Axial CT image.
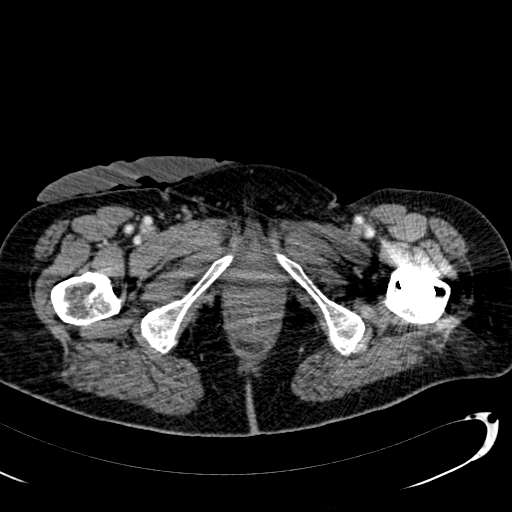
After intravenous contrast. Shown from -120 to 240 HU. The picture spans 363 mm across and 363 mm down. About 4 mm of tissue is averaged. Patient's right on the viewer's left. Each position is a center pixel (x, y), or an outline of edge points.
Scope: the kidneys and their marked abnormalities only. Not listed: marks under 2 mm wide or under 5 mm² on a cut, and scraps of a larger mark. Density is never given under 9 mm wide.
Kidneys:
This slice is about 18 cm below the level of the kidneys and shows no kidney.